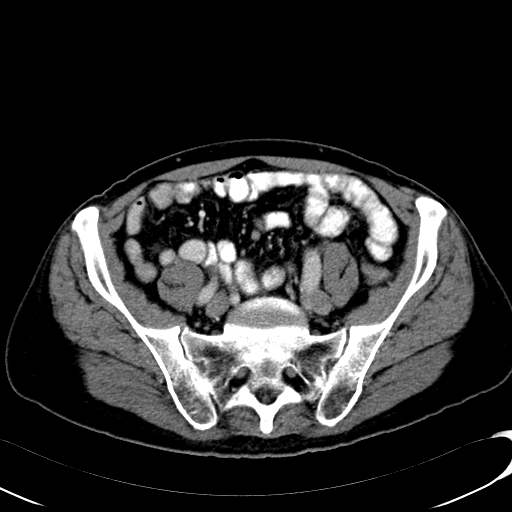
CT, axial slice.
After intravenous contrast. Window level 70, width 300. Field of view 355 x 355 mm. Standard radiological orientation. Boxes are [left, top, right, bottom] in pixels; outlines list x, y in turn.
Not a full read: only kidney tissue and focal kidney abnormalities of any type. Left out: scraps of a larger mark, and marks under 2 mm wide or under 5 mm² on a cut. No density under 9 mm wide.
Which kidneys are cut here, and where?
No kidney is on this slice, which lies about 7 cm below the level of the kidneys.
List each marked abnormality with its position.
None.